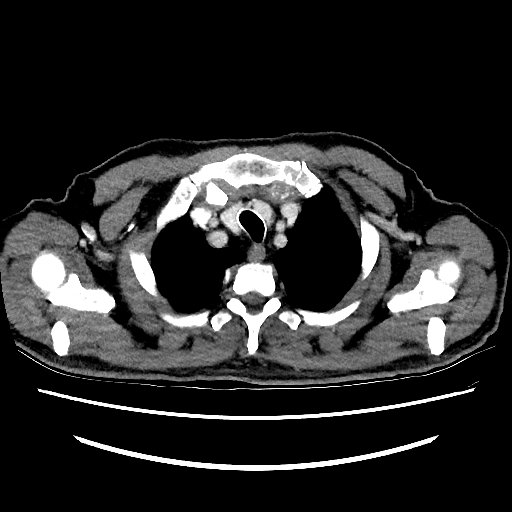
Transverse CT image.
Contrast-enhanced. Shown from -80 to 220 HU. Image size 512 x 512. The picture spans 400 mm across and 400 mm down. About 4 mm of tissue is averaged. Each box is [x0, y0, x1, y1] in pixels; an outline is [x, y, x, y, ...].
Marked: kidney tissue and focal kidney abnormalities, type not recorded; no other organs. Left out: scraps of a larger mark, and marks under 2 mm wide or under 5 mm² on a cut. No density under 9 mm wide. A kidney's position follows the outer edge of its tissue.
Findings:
No kidney is on this slice, which lies roughly 21 cm above the level of the kidneys.